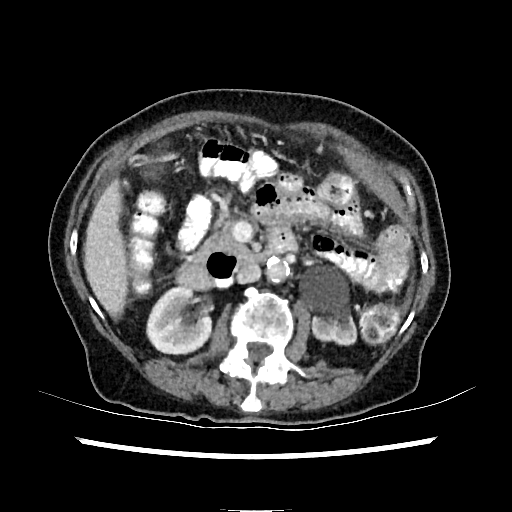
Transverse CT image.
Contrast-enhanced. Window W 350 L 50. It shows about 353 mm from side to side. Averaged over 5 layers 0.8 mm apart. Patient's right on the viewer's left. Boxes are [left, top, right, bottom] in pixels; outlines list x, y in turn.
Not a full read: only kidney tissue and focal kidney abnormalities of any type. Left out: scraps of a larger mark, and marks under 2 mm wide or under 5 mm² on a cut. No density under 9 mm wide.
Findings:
Right kidney [145, 285, 214, 356], at the level of its mid portion. Left kidney [310, 314, 358, 347].
No focal abnormality is marked in either kidney on this image.